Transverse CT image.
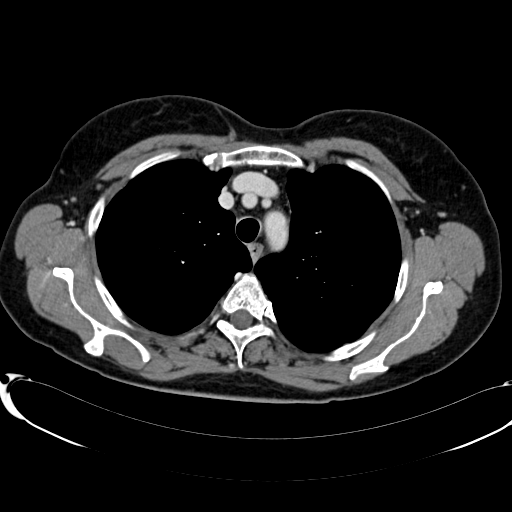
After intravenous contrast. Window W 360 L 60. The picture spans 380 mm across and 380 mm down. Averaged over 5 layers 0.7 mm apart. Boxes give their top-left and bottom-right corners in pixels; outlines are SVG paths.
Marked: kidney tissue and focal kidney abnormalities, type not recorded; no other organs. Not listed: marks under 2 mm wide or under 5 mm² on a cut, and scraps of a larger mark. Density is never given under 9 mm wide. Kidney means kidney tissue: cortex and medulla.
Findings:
The slice lies above the level of the kidneys, by roughly 23 cm; no kidney tissue is cut.